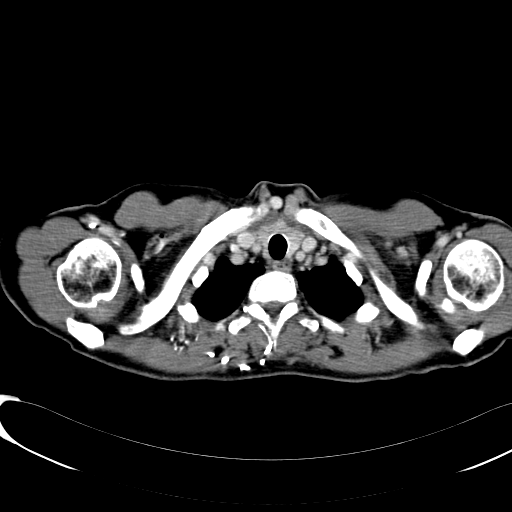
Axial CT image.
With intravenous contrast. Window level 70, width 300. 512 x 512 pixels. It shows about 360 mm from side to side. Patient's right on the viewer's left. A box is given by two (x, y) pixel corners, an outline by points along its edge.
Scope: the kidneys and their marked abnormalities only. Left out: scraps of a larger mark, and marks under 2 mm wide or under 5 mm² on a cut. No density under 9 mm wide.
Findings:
No kidney is on this slice, which lies about 24 cm above the level of the kidneys.